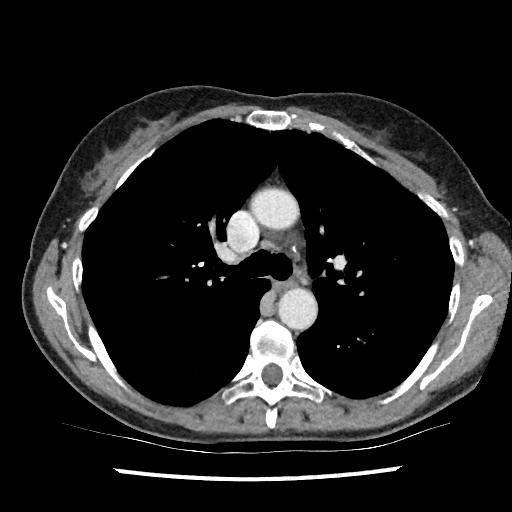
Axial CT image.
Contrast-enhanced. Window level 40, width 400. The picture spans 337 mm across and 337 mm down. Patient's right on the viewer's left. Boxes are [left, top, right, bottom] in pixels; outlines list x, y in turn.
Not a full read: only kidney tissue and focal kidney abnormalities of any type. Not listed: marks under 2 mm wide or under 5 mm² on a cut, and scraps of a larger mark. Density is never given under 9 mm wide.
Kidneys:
The slice lies above the level of the kidneys, by about 17 cm; no kidney tissue is cut.